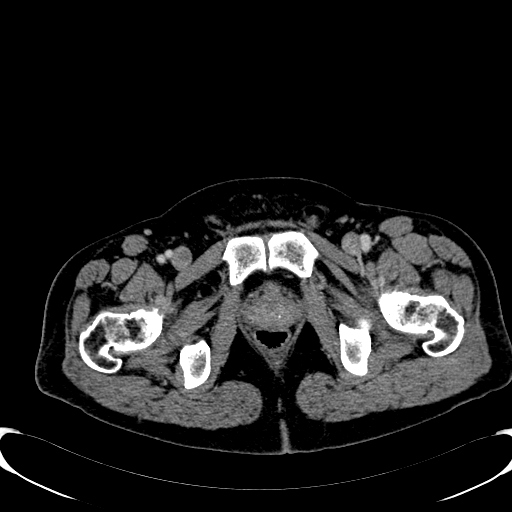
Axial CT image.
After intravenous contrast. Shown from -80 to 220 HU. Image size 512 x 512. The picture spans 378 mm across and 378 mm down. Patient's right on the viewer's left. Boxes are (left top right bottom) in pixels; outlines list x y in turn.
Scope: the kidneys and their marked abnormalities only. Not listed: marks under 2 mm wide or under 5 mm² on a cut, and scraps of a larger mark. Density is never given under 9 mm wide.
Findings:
This slice is about 17 cm below the level of the kidney and shows no kidney.